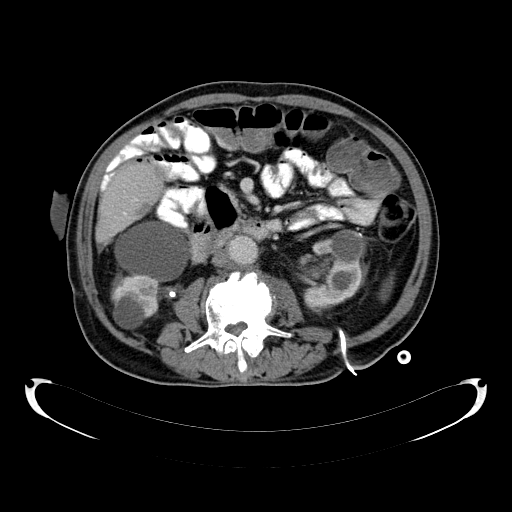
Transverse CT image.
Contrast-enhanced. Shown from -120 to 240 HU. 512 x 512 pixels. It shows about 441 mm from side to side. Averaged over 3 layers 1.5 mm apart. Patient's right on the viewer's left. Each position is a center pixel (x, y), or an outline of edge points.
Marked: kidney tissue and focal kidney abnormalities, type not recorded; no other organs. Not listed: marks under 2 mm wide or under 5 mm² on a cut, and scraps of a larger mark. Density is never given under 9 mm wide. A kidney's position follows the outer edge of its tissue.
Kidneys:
Right kidney tissue: outline (129, 273) (142, 274) (160, 281) (157, 310) (152, 316) (147, 319) (144, 319) (145, 316) (141, 306) (130, 297) (125, 296) (118, 302) (113, 302) (113, 291) (116, 285) (121, 281) (123, 276) (128, 277) (130, 275). Left kidney tissue: outline (327, 240) (331, 240) (329, 247) (345, 264) (351, 263) (361, 257) (362, 282) (360, 290) (358, 290) (358, 293) (356, 292) (345, 302) (333, 307) (323, 309) (320, 309) (319, 307) (312, 308) (307, 304) (306, 291) (315, 288) (326, 287) (329, 283) (338, 291) (343, 291) (349, 286) (352, 280) (351, 277) (345, 271) (341, 270) (336, 272) (333, 275) (332, 280) (329, 281) (329, 275) (332, 266) (332, 256) (332, 255) (331, 258) (324, 255) (316, 255) (313, 253) (313, 247) (316, 244), cut through its interpolar region.
16 x 6 mm lesion of the right kidney, at center (117, 282).
The right kidney has a lesion of 31 x 26 mm, posterolateral part, at center (129, 312); about 10 HU inside, near water density.
Lesion of the right kidney, 64 x 51 mm, outline (150, 220) (165, 222) (176, 228) (185, 237) (188, 243) (189, 258) (184, 269) (174, 279) (168, 281) (159, 281) (141, 274) (130, 273) (123, 270) (116, 262) (114, 249) (119, 238) (127, 231); attenuation near 15 HU, close to water in density, hypodense to the adjacent parenchyma (105 HU).
Right renal lesion, at center (151, 287); smaller than 5 mm in this plane.
Lesion of the left kidney, anterior part, 29 x 28 mm, at center (346, 247); about 20 HU inside, close to water in density.
Lesion of the left kidney, 18 x 17 mm, at center (341, 280); about 15 HU inside, near water density.